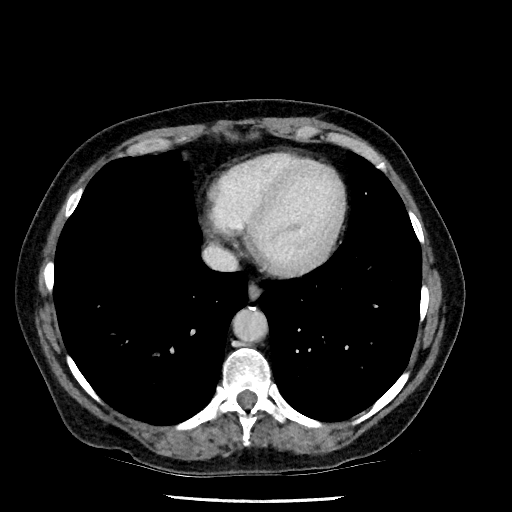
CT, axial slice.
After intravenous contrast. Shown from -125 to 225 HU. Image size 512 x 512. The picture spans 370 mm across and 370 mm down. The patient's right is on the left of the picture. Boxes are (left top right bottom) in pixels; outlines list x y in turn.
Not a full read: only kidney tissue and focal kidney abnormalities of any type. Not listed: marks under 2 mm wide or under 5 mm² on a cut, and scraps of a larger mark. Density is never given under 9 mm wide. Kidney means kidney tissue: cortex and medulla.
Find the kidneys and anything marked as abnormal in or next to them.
The slice lies above the level of the kidneys, by roughly 7 cm; no kidney tissue is cut.